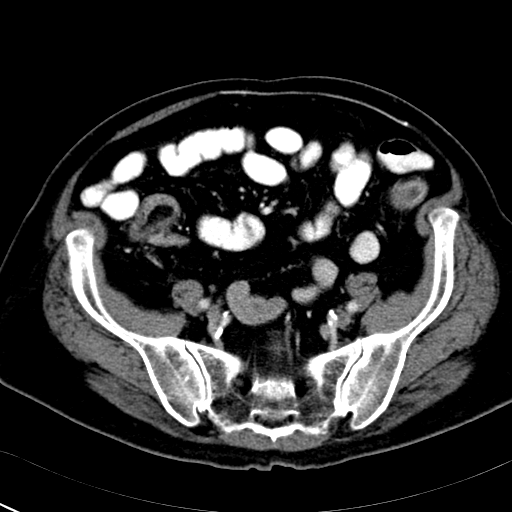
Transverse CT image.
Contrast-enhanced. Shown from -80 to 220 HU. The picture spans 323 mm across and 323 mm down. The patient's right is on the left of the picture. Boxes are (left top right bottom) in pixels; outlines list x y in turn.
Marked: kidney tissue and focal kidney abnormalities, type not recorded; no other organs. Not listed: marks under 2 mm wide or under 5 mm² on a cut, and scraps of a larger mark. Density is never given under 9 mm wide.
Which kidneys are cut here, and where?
No kidney is on this slice, which lies roughly 8 cm below the level of the kidneys.
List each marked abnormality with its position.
None.